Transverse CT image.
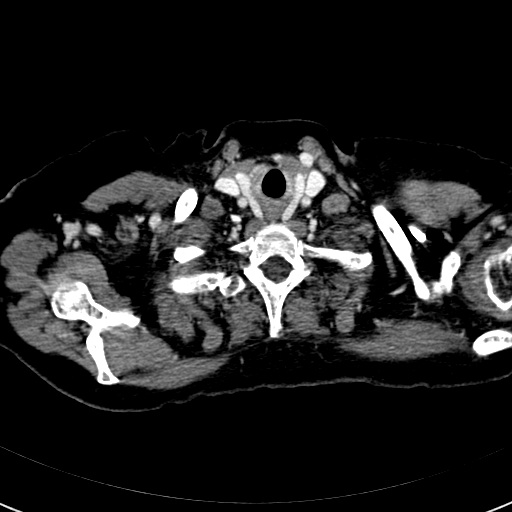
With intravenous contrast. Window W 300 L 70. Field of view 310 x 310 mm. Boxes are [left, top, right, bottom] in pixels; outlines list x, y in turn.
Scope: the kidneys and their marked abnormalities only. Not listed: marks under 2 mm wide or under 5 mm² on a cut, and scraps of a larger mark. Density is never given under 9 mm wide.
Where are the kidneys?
No kidney is on this slice, which lies about 24 cm above the level of the kidneys.
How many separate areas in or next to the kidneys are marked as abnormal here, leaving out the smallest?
None.